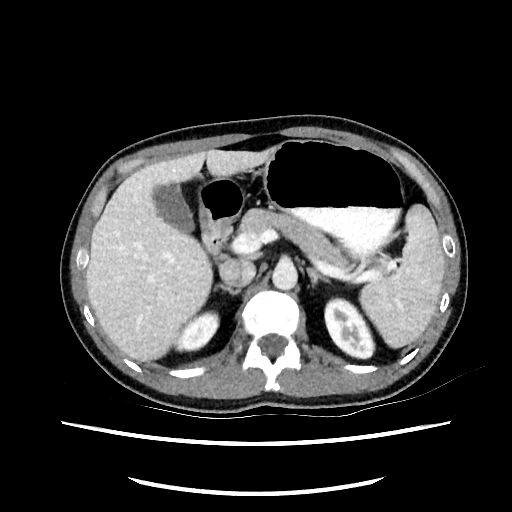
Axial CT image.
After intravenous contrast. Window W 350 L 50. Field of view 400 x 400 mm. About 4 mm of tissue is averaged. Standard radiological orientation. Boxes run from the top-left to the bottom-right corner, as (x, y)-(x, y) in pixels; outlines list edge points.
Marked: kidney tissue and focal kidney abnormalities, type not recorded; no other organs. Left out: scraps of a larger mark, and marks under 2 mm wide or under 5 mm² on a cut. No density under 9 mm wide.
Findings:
Right kidney tissue: (174, 310)-(221, 354), cut through its upper pole. Left kidney tissue: (322, 297)-(376, 361); the slice crosses its upper pole.
No focal abnormality is recorded in either kidney on this cut.